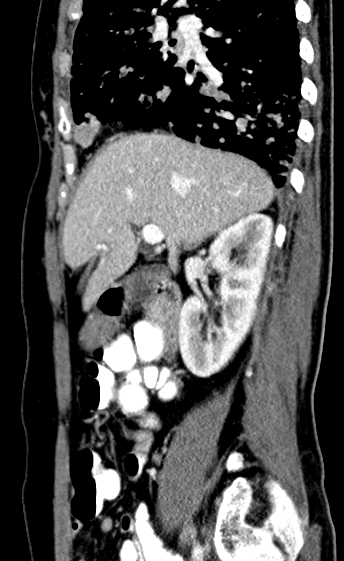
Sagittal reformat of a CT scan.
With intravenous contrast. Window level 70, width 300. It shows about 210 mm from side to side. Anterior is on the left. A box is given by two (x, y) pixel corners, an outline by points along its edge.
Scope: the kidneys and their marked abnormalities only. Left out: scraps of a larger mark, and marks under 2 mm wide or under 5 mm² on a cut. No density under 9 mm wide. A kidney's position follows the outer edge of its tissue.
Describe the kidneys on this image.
The right renal parenchyma is at (177, 212)-(276, 379).